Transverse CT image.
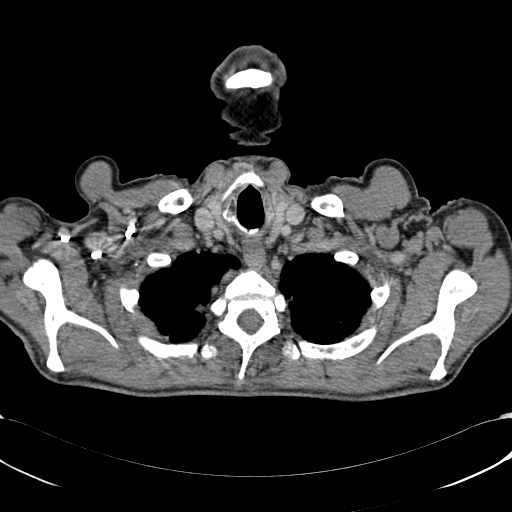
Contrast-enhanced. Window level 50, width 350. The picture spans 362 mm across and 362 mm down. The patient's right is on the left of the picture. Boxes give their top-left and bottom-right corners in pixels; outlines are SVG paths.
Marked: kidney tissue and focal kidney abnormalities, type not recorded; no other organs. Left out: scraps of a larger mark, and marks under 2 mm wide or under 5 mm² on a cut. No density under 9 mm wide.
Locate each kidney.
No kidney is on this slice, which lies roughly 28 cm above the level of the kidneys.
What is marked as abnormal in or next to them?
None.